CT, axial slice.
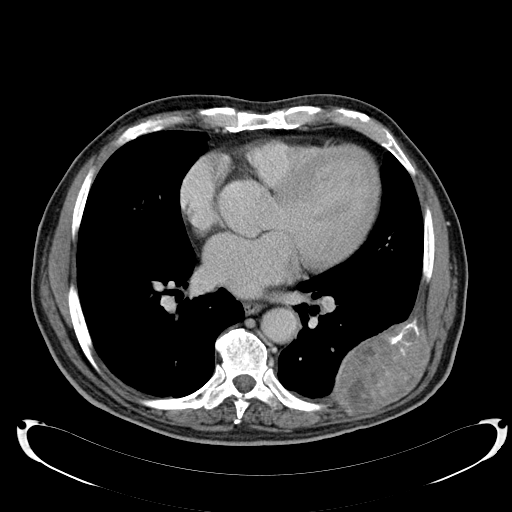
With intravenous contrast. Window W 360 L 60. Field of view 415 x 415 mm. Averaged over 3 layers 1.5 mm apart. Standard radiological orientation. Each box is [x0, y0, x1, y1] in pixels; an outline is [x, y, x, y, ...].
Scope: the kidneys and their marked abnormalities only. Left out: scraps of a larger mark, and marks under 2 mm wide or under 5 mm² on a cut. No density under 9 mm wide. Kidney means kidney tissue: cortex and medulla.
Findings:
This slice is about 14 cm above the level of the kidneys and shows no kidney.